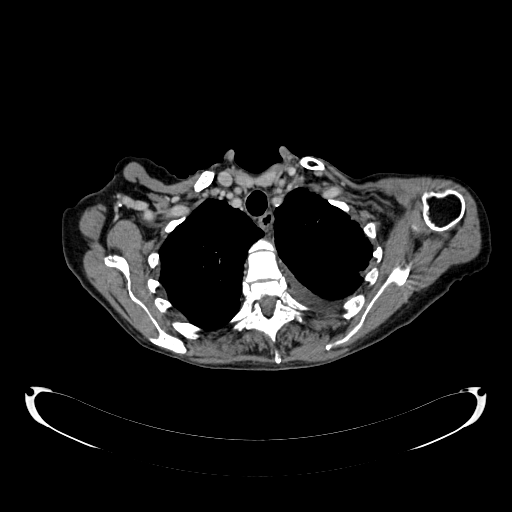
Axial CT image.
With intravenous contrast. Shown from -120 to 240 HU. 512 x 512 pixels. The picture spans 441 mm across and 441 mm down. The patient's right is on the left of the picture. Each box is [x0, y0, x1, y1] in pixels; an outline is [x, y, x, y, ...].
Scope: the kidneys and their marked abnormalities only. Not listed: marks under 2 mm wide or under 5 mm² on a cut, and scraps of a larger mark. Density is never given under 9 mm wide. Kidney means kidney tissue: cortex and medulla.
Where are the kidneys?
No kidney is on this slice, which lies roughly 19 cm above the level of the kidneys.
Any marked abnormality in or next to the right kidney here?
No.
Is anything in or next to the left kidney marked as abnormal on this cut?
No.